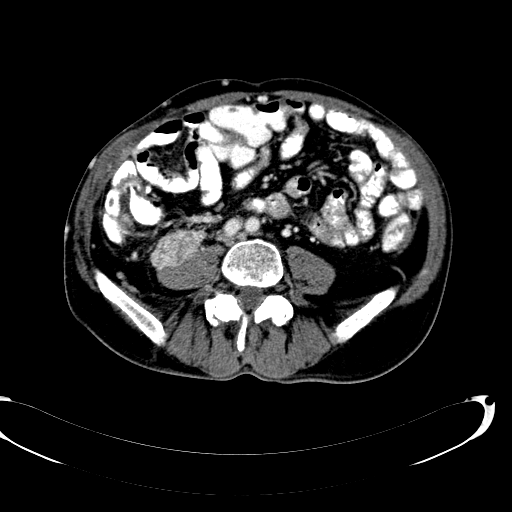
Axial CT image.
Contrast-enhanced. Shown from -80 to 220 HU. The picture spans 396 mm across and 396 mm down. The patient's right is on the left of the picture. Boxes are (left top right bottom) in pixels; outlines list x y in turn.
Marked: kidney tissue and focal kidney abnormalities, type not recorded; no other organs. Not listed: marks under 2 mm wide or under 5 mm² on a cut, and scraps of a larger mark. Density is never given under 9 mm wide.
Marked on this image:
No kidney is on this slice, which lies less than 3 cm below the level of the kidney.